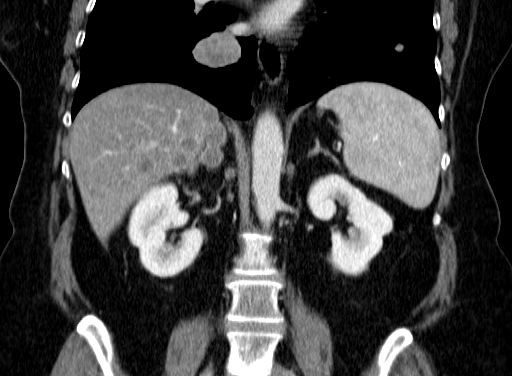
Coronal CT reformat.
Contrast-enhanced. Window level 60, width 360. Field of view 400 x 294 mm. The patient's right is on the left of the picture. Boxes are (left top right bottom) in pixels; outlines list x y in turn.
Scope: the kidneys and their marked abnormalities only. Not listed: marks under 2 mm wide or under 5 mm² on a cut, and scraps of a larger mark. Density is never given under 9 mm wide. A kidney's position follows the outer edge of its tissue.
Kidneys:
The right renal parenchyma is at (127 183 205 279). The left renal parenchyma is at (306 173 395 277).
No focal lesion is recorded in either kidney on this cut.